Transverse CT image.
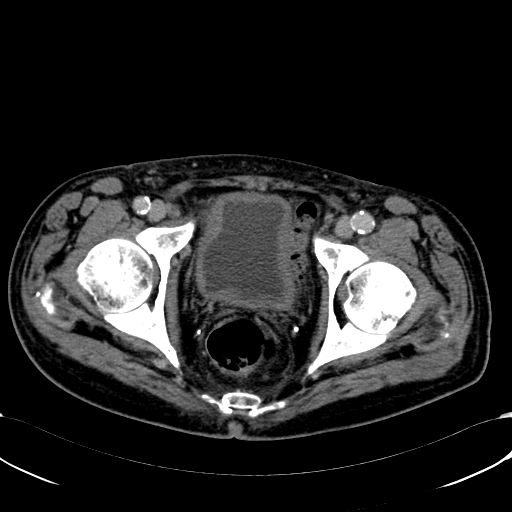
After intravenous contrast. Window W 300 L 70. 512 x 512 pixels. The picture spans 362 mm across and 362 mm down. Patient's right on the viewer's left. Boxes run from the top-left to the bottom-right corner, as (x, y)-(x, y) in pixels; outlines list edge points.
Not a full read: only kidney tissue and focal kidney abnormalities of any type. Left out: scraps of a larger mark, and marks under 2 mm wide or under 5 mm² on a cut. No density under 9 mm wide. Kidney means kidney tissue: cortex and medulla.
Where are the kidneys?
This slice is about 15 cm below the level of the kidneys and shows no kidney.
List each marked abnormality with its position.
None.